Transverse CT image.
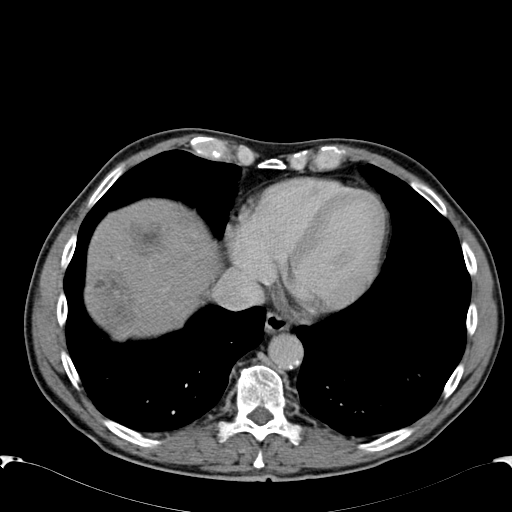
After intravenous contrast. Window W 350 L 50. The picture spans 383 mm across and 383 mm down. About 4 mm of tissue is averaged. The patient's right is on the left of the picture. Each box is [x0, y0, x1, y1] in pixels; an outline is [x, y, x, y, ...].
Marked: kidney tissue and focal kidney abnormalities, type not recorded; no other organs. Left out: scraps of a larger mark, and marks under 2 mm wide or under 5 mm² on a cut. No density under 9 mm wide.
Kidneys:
This slice is roughly 5 cm above the level of the kidneys and shows no kidney.